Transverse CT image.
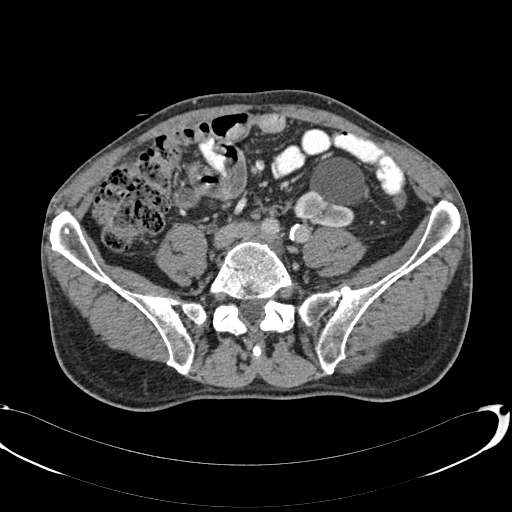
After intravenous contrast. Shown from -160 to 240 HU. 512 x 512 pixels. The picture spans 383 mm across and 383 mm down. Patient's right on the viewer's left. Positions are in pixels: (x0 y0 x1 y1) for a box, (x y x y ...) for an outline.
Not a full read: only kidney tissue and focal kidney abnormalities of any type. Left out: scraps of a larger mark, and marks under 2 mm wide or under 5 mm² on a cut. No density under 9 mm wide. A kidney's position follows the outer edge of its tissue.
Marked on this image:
No right kidney on this image. The left renal parenchyma is at (291 190 355 230), at the level of its lower third.
The left kidney shows no marked lesion here.